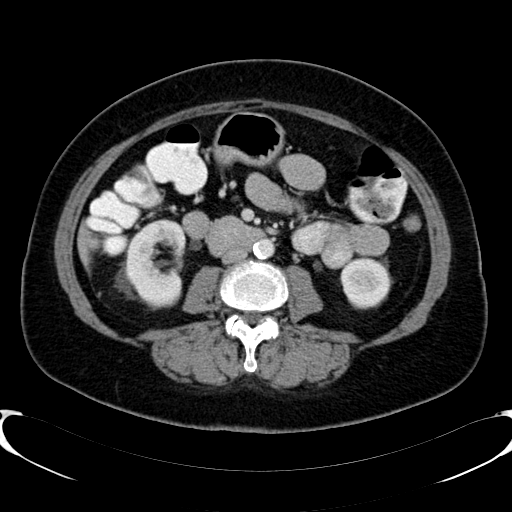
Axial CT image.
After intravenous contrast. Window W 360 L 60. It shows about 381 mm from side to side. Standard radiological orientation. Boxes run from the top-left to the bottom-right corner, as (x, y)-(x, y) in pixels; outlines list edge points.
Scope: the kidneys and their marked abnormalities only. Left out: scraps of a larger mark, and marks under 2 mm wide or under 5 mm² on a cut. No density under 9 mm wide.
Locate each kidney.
The right renal parenchyma is at (124, 218)-(188, 310). Left kidney tissue: (339, 256)-(392, 310), cut through its lower pole.
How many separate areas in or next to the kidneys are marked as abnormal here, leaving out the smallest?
One.
Right renal abnormality, at (158, 228)-(164, 235); smaller than 5 mm in this plane.
No abnormality is recorded in the left kidney on this cut.